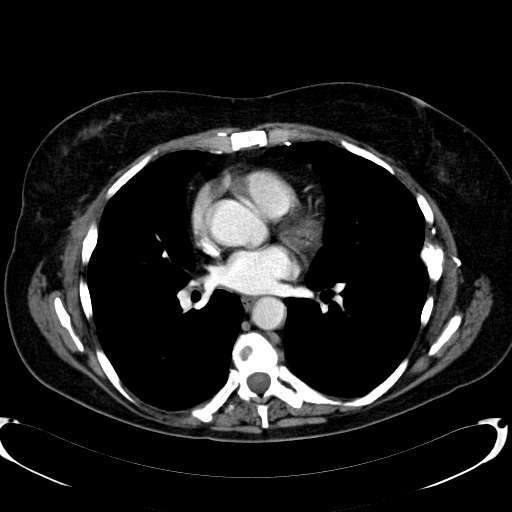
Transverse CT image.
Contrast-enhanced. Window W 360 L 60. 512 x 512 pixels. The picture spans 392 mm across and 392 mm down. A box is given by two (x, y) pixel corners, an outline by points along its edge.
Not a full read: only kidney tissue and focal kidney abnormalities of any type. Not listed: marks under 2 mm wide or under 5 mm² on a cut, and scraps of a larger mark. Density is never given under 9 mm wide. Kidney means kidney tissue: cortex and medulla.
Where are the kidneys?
This slice is roughly 14 cm above the level of the kidneys and shows no kidney.
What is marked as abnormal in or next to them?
None.